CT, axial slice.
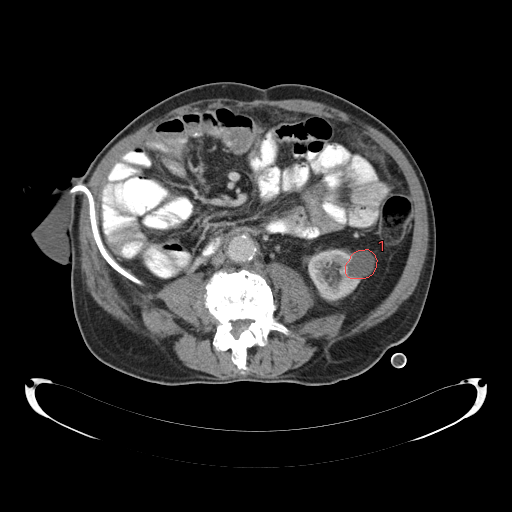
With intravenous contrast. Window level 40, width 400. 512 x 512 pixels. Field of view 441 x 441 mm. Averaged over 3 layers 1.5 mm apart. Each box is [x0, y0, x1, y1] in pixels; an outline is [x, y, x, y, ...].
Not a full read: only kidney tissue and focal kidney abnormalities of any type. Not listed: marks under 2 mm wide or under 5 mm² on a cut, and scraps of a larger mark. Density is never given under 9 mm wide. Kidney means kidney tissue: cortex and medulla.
On the right, this cut meets only the focal abnormality; it joins the kidney tissue on other slices. Left kidney tissue: outline [327, 249, 341, 249, 348, 253, 355, 252, 347, 266, 347, 273, 351, 277, 362, 277, 360, 284, 352, 293, 342, 299, 333, 302, 323, 300, 320, 297, 308, 274, 308, 265, 311, 258, 319, 251]; the slice crosses its lower pole.
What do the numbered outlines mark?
1. 28 by 22 mm focal abnormality of the left kidney, lateral part, attenuation near 15 HU, close to water in density.
Marked but not outlined on the picture:
Focal abnormality of the right kidney, at [138, 242, 151, 262]; only its edge is cut here.
Left renal focal abnormality, at [301, 254, 313, 267]; only its edge is cut here.